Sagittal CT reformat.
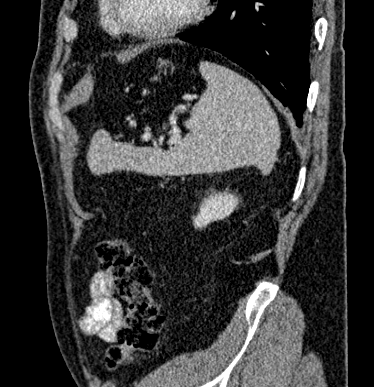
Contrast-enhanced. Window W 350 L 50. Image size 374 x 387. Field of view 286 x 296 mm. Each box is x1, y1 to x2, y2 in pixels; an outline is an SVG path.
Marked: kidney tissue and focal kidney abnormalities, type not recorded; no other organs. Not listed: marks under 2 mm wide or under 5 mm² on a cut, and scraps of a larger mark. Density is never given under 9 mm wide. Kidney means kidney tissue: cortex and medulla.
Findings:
The left renal parenchyma is at x1=191 y1=190 x2=240 y2=231.
No lesion is recorded in the left kidney on this cut.